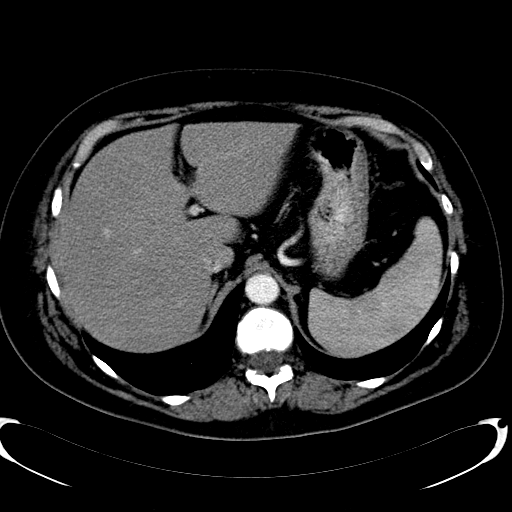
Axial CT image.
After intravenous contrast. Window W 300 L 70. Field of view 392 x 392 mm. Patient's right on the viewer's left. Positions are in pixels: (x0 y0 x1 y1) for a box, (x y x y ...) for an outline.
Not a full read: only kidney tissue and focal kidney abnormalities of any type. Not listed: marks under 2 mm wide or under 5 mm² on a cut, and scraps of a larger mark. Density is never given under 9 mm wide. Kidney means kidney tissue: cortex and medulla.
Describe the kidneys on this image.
This slice is roughly 3 cm above the level of the kidneys and shows no kidney.